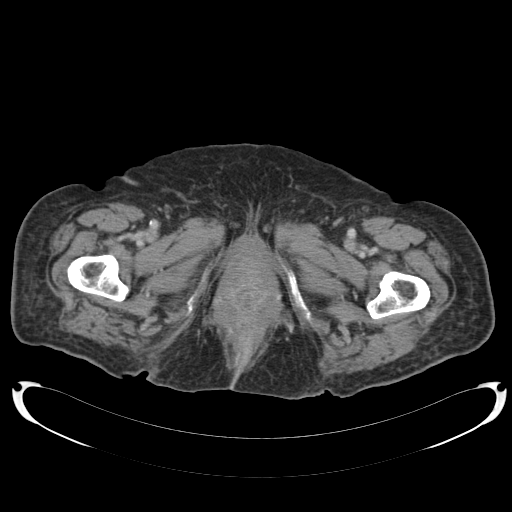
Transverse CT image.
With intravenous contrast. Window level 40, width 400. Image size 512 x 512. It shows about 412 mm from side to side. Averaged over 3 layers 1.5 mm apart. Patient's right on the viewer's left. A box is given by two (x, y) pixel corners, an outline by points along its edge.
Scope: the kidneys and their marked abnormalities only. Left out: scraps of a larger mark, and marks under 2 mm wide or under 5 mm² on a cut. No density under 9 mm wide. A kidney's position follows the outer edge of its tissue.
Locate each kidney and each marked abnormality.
No kidney is on this slice, which lies about 22 cm below the level of the kidneys.